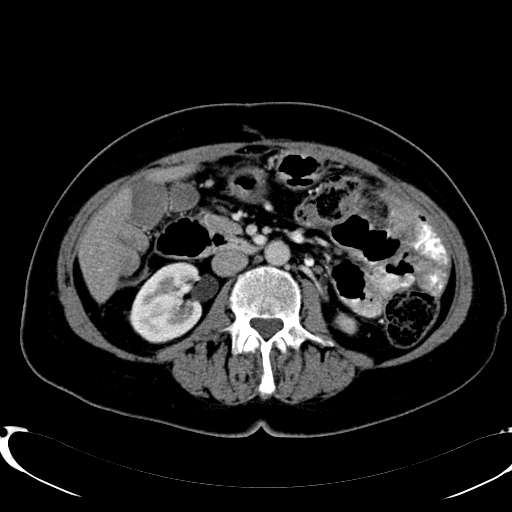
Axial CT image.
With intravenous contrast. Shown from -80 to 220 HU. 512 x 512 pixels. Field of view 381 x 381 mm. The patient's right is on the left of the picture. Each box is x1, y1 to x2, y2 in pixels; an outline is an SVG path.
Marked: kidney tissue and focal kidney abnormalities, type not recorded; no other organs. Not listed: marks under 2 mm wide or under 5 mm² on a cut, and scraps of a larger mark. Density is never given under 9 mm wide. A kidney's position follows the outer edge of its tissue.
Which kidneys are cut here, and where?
Right kidney x1=128 y1=260 x2=204 y2=345. Left kidney tissue: x1=334 y1=311 x2=359 y2=337, cut through its lower pole.
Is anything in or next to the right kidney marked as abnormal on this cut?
No. No focal abnormality is marked in the right kidney on this image.
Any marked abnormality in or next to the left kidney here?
No. No focal abnormality is recorded in the left kidney on this cut.